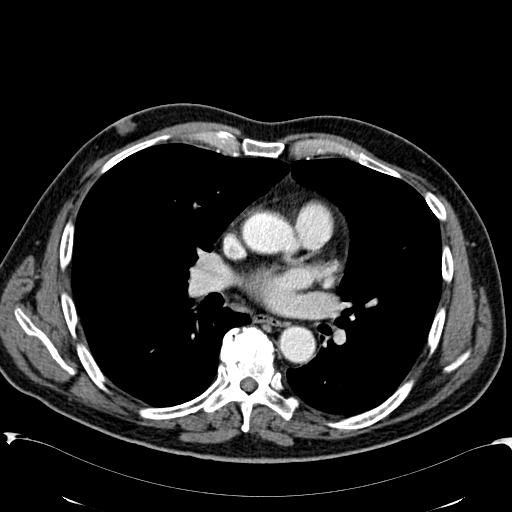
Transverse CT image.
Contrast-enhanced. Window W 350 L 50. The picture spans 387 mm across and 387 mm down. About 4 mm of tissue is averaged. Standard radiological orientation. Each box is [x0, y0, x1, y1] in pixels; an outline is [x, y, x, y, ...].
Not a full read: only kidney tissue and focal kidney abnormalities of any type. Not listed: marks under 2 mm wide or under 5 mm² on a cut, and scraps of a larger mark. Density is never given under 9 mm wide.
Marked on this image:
The slice lies above the level of the kidneys, by about 12 cm; no kidney tissue is cut.